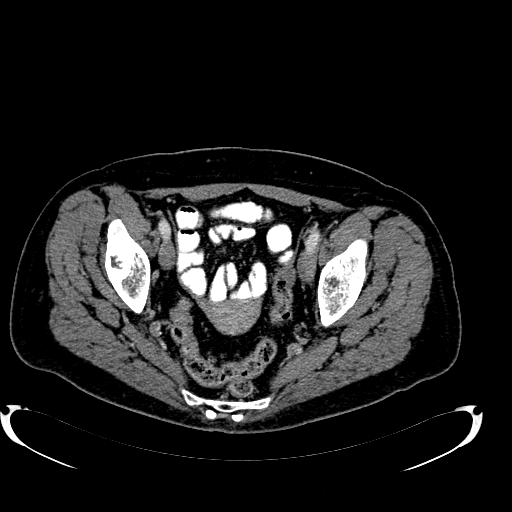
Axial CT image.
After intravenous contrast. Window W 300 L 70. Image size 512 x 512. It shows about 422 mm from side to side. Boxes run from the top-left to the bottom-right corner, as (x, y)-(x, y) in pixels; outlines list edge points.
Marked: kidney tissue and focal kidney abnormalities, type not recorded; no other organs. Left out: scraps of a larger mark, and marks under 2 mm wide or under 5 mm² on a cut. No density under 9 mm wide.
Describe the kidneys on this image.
The slice lies below the level of the kidneys, by roughly 14 cm; no kidney tissue is cut.